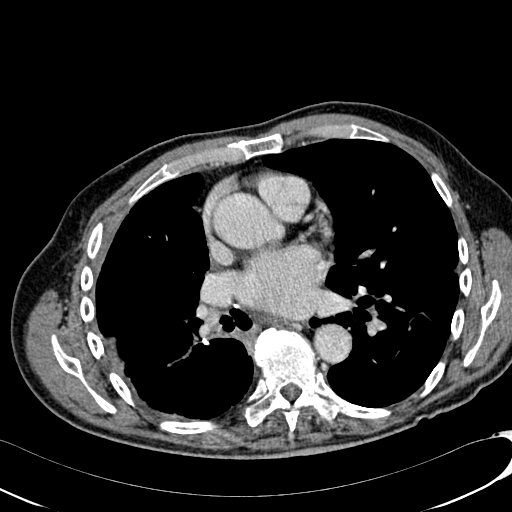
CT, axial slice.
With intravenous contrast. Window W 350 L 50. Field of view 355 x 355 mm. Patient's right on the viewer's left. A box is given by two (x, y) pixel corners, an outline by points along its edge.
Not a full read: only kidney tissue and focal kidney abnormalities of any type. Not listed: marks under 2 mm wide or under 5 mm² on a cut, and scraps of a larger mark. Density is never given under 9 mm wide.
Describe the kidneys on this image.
This slice is about 12 cm above the level of the kidneys and shows no kidney.